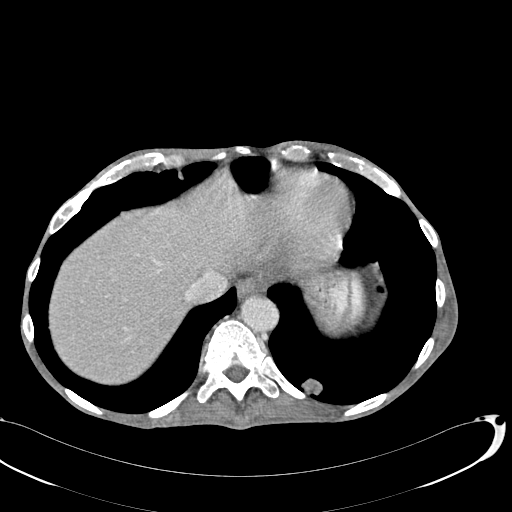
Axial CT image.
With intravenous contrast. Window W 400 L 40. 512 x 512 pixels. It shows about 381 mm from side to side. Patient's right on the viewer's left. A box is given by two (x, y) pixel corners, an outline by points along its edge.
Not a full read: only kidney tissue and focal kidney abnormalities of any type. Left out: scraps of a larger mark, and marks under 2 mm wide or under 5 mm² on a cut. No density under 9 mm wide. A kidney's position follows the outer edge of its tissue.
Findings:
The slice lies above the level of the kidney, by about 9 cm; no kidney tissue is cut.